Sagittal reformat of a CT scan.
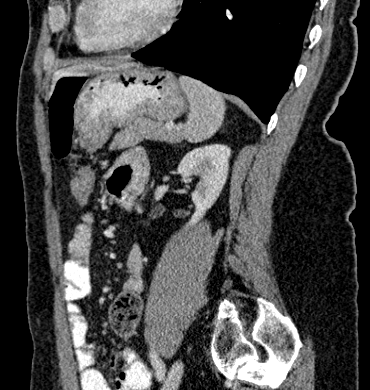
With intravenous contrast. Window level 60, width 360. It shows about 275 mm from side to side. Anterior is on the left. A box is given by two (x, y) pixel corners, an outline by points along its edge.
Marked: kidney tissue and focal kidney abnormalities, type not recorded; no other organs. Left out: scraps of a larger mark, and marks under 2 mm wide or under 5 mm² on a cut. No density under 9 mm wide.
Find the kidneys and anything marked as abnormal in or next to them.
Left kidney (176, 142)-(233, 223).
The left kidney shows no marked lesion here.